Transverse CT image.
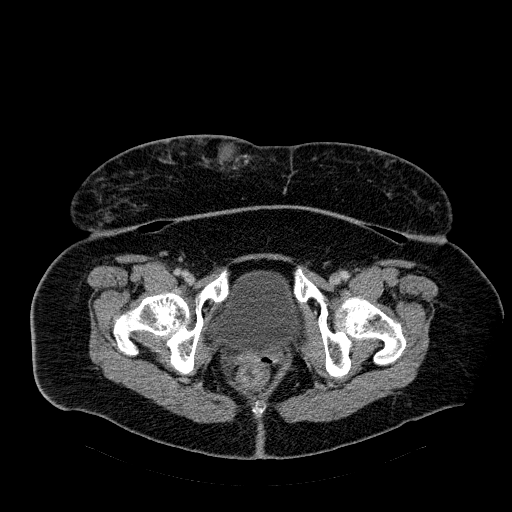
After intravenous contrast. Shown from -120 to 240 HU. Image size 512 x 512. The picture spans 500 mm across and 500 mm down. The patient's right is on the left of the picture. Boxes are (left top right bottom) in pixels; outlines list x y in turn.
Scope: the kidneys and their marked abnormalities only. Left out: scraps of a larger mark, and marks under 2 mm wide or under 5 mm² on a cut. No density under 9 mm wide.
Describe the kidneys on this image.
The slice lies below the level of the kidneys, by roughly 22 cm; no kidney tissue is cut.